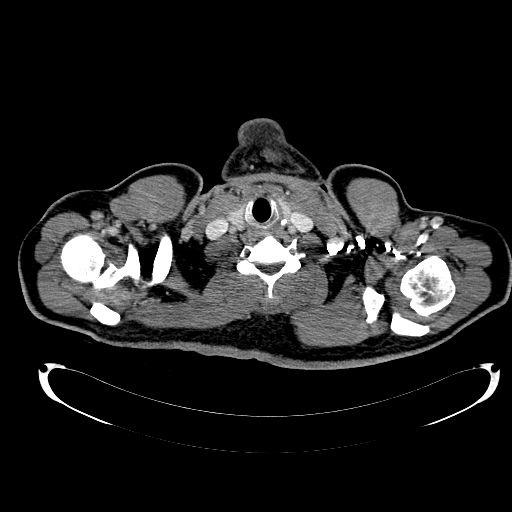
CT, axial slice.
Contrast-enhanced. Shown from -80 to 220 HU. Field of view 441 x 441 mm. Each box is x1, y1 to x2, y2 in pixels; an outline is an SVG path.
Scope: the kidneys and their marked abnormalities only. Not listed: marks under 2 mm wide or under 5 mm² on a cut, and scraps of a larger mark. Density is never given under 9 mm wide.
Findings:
No kidney is on this slice, which lies about 27 cm above the level of the kidneys.